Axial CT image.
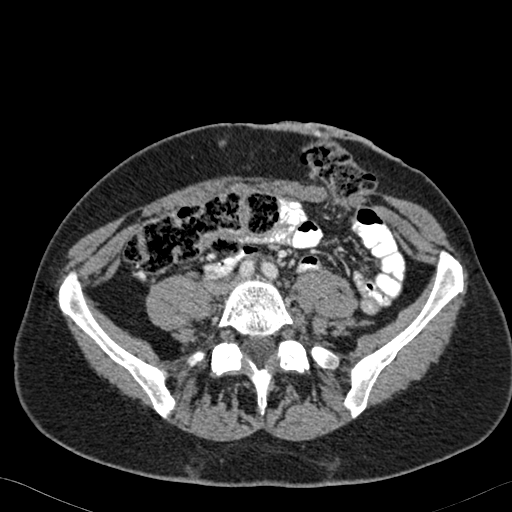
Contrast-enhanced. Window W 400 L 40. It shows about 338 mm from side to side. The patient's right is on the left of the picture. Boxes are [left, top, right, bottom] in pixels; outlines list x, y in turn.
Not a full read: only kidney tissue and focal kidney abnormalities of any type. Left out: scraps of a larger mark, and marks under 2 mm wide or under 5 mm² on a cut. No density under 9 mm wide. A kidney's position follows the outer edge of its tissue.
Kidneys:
The slice lies below the level of the kidneys, by roughly 4 cm; no kidney tissue is cut.